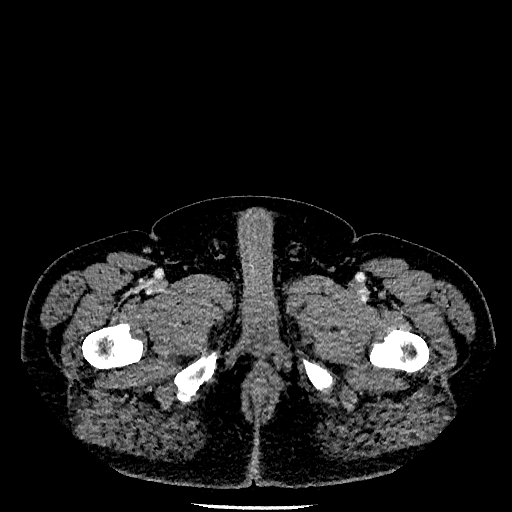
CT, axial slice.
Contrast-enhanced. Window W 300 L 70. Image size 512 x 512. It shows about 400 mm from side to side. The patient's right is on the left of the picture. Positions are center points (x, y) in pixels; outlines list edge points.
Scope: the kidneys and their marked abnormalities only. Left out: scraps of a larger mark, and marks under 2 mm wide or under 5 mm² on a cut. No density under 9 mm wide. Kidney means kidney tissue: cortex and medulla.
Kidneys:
The slice lies below the level of the kidney, by roughly 22 cm; no kidney tissue is cut.